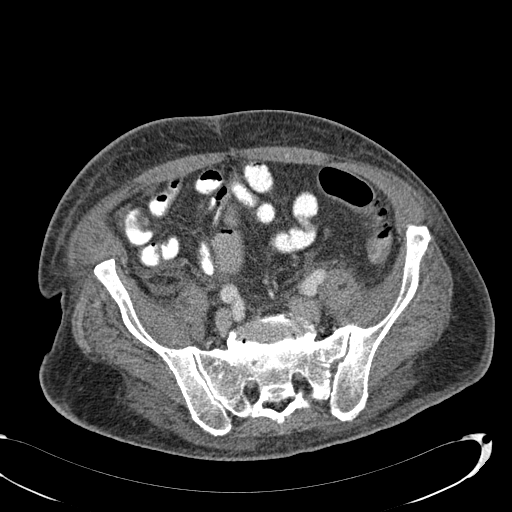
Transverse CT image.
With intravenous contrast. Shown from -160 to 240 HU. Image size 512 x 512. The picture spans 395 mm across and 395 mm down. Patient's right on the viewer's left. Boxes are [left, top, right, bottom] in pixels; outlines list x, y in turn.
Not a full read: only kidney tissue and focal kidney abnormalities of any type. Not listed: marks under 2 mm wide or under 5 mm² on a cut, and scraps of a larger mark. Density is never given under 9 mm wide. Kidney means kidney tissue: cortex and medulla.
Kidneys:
This slice is roughly 3 cm below the level of the kidneys and shows no kidney.